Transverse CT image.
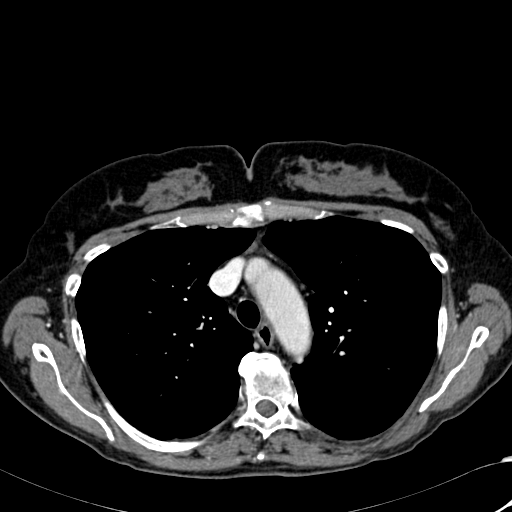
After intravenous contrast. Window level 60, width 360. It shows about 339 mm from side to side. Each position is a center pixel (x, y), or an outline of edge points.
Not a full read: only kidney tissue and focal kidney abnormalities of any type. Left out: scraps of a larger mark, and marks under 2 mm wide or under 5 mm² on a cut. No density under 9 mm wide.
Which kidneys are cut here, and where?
No kidney is on this slice, which lies about 19 cm above the level of the kidney.
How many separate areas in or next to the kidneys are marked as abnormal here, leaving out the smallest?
None.